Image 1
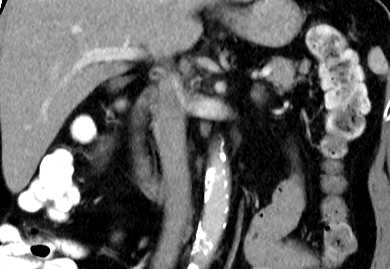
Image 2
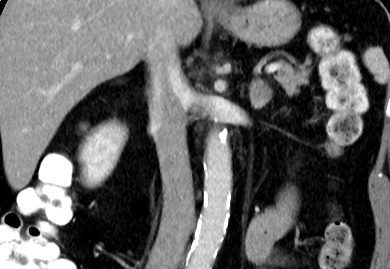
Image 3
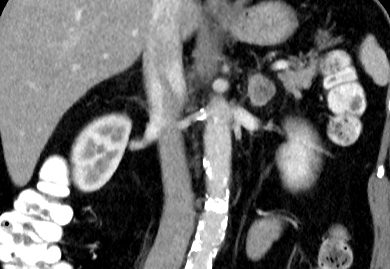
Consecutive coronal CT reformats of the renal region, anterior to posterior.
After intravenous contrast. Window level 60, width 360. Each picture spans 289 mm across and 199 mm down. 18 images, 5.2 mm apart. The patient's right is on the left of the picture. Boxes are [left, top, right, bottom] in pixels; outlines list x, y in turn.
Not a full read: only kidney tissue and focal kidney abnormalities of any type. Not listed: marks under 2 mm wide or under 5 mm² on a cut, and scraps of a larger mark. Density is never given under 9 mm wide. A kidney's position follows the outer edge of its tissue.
Right kidney: first seen on image 2. The left kidney comes into view on image 3. Image 2: right kidney [77, 120, 128, 190].
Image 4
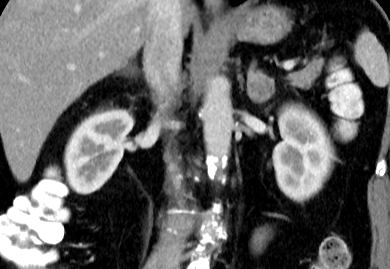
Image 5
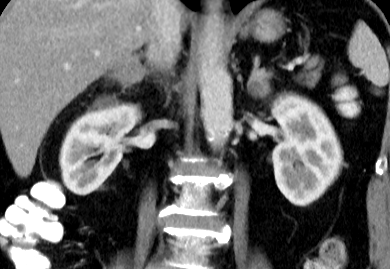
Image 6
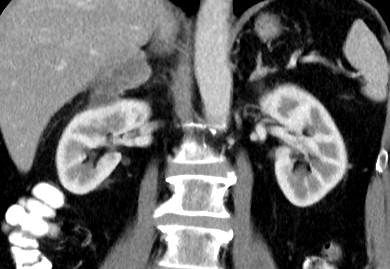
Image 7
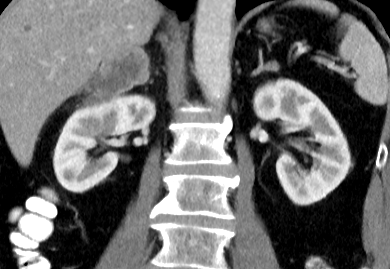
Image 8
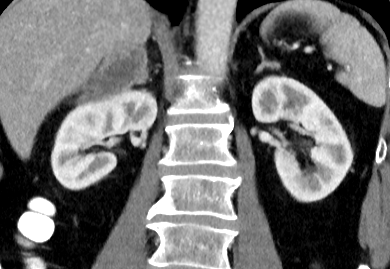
On image 7, right kidney outline [129, 95, 143, 97, 151, 102, 152, 105, 155, 107, 155, 115, 153, 120, 144, 129, 128, 131, 113, 136, 99, 137, 92, 147, 87, 151, 86, 157, 89, 160, 95, 160, 106, 153, 114, 153, 118, 157, 118, 163, 115, 169, 105, 180, 86, 192, 74, 193, 66, 190, 58, 181, 54, 169, 54, 152, 62, 129, 66, 122, 74, 112, 82, 107, 115, 100] and left kidney [252, 77, 353, 208]. The left kidney has a focal abnormality of 6 by 3 mm, lower pole, seen on image 6, [296, 190, 306, 196]. A mass on the right continues beyond image 8.
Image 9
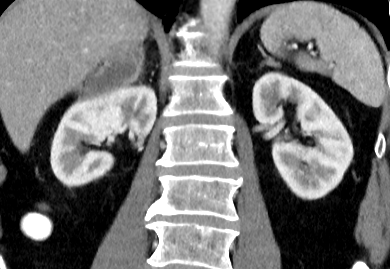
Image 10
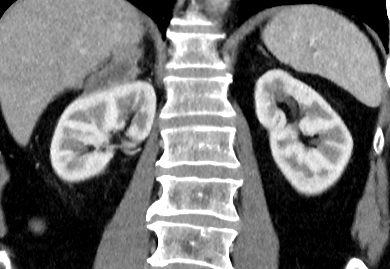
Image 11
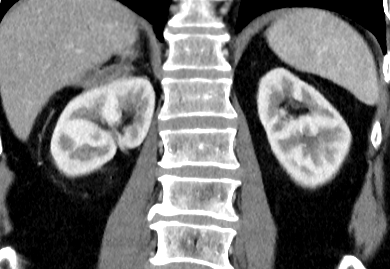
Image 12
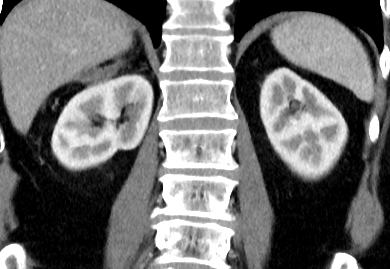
On image 10, right kidney outline [132, 81, 142, 81, 148, 83, 152, 87, 156, 97, 155, 116, 149, 134, 143, 141, 134, 143, 128, 137, 128, 131, 133, 122, 134, 117, 131, 115, 124, 116, 123, 124, 119, 128, 112, 130, 106, 135, 107, 142, 112, 147, 112, 157, 104, 171, 99, 175, 87, 180, 74, 182, 65, 181, 57, 174, 51, 163, 50, 149, 54, 132, 66, 108, 74, 101, 90, 93, 119, 86, 124, 83] and left kidney [253, 67, 355, 197]. A mass on the right continues beyond image 12.
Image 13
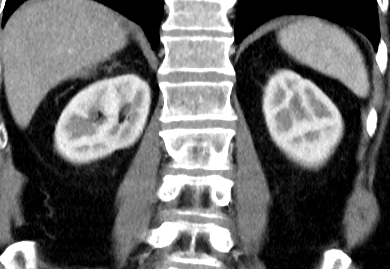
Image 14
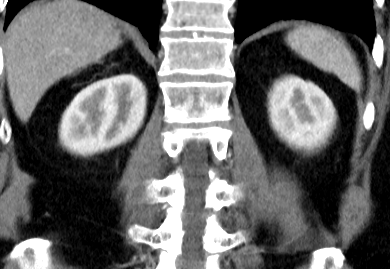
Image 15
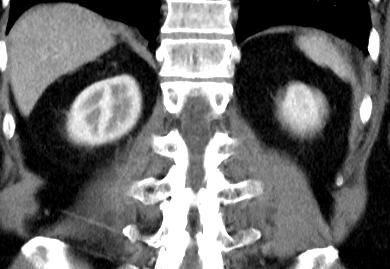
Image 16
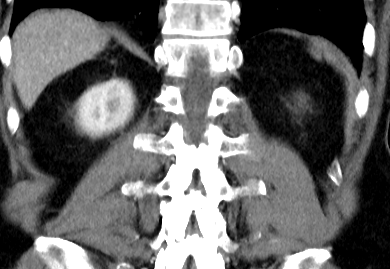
Image 13: right kidney [54, 71, 152, 166] and left kidney [261, 67, 345, 170]. Mass next to the right kidney, 60 by 32 mm, on images 4 to 13, widest on image 7 at outline [129, 50, 142, 50, 146, 53, 149, 59, 147, 66, 149, 78, 147, 81, 143, 84, 132, 88, 125, 93, 122, 93, 119, 97, 115, 99, 91, 106, 83, 106, 86, 101, 87, 93, 82, 88, 85, 83, 89, 81, 90, 76, 99, 68, 102, 62, 109, 56, 116, 52]; probably arising from the adrenal gland; mean about 50 HU, lower than the kidney tissue beside it (about 170 HU). The left kidney ends on image 15.
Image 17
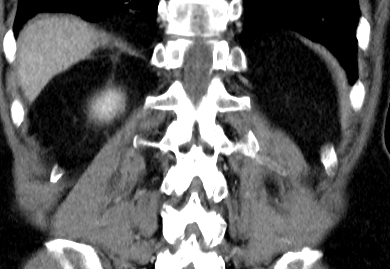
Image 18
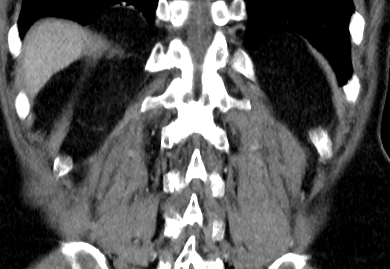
On image 17, right kidney [93, 88, 123, 122]. Images 17 to 18: no focal abnormality recorded. Right kidney: last seen on image 17.
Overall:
Right kidney: about 200 mL of kidney tissue, no marked focal abnormalities, not counting the mass next to it (probably arising from the adrenal gland).
Left kidney: about 11 cm long, about 200 mL of kidney tissue, one marked focal abnormality seen on these images.